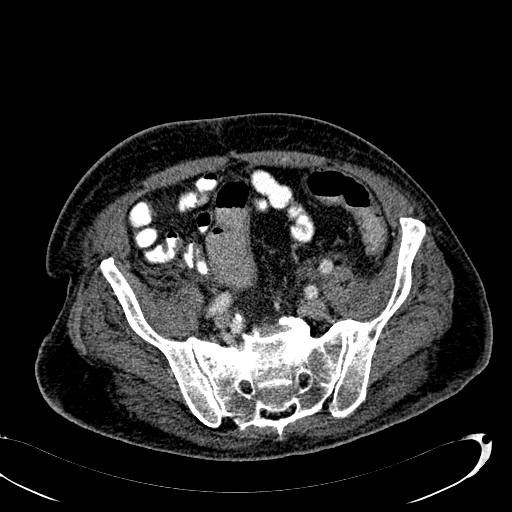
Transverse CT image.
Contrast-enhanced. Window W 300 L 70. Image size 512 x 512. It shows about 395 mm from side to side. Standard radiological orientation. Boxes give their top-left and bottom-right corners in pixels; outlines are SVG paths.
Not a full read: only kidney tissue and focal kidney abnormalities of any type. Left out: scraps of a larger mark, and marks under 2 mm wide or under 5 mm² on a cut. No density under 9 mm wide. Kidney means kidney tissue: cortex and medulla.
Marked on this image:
The slice lies below the level of the kidneys, by roughly 4 cm; no kidney tissue is cut.